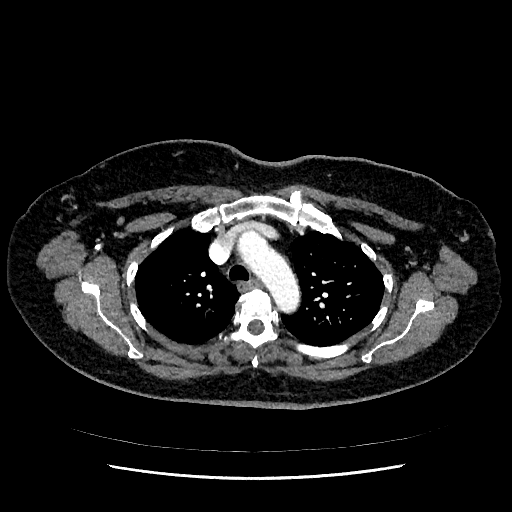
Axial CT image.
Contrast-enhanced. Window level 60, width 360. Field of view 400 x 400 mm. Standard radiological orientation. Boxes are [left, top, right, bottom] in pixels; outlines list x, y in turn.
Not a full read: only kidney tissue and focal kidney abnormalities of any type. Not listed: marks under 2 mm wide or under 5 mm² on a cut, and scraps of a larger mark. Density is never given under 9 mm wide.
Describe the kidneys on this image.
The slice lies above the level of the kidneys, by about 17 cm; no kidney tissue is cut.